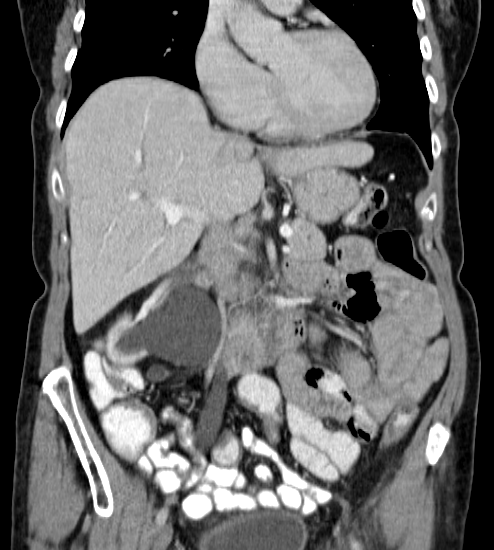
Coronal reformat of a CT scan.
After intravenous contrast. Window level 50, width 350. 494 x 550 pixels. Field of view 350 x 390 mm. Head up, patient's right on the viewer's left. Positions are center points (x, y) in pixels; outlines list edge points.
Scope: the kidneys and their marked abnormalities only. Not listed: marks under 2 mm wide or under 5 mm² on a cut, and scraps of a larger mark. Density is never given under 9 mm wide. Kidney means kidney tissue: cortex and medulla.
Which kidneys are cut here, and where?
Right kidney tissue: outline (128, 315) (131, 315) (133, 317) (133, 320) (136, 323) (132, 325) (132, 328) (129, 331) (126, 331) (123, 333) (122, 346) (127, 351) (144, 350) (147, 353) (143, 355) (137, 362) (130, 364) (118, 364) (113, 361) (111, 356) (107, 355) (108, 348) (107, 338) (110, 335) (110, 331) (114, 325) (120, 319). The left kidney is not seen on this cut.
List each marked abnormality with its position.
The right kidney shows no marked focal lesion here.